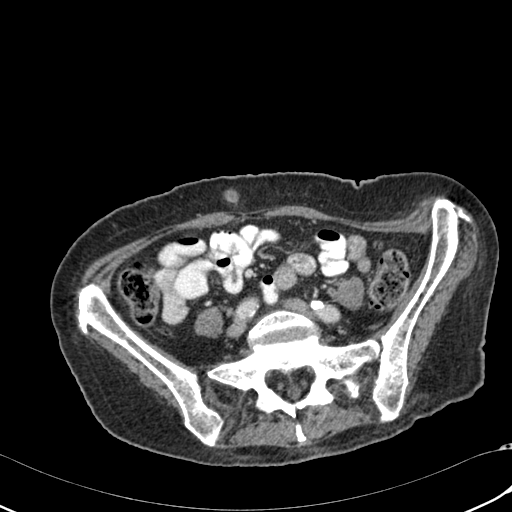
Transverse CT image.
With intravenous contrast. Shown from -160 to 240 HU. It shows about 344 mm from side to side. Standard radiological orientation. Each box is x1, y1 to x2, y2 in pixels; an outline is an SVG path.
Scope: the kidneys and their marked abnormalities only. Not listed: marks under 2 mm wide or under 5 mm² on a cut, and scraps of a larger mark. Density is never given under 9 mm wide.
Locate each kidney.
The slice lies below the level of the kidneys, by roughly 5 cm; no kidney tissue is cut.
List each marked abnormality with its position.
None.